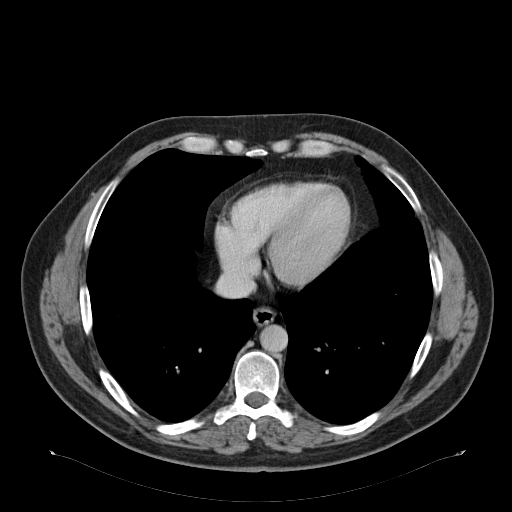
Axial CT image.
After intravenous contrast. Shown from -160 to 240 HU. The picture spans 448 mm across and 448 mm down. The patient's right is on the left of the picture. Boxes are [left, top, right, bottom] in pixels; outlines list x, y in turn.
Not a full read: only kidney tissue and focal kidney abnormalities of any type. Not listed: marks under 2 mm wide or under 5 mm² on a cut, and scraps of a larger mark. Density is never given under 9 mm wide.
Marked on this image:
The slice lies above the level of the kidneys, by roughly 9 cm; no kidney tissue is cut.